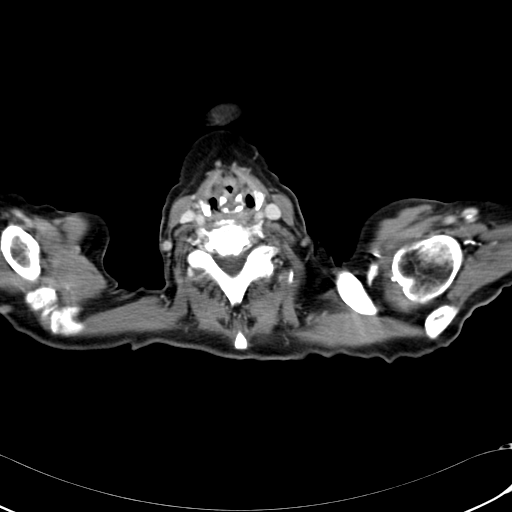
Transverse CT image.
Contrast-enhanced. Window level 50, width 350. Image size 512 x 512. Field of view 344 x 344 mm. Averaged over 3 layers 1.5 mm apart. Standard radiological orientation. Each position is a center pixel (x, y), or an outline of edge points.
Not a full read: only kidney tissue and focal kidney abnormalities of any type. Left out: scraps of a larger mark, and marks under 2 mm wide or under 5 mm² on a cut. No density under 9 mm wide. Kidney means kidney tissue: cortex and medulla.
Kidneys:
The slice lies above the level of the kidneys, by about 26 cm; no kidney tissue is cut.